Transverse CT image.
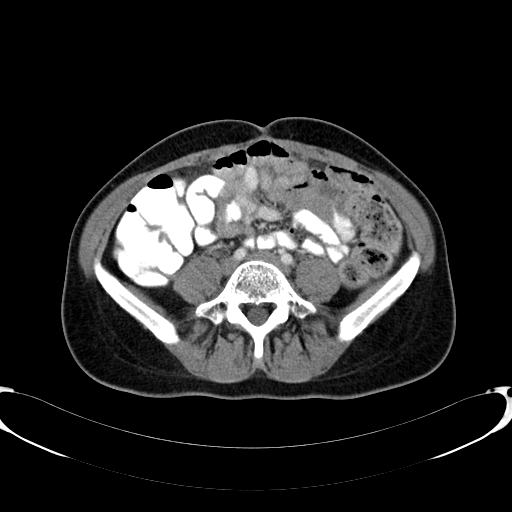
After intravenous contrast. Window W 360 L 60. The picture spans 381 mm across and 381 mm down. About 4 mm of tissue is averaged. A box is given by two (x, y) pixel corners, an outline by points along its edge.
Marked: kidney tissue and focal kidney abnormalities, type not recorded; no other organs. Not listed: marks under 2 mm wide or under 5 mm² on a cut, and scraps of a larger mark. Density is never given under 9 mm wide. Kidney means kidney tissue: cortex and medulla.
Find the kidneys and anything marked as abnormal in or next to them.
No kidney is on this slice, which lies about 3 cm below the level of the kidneys.